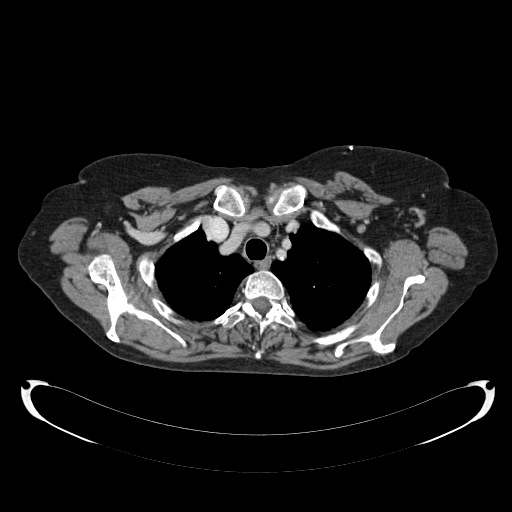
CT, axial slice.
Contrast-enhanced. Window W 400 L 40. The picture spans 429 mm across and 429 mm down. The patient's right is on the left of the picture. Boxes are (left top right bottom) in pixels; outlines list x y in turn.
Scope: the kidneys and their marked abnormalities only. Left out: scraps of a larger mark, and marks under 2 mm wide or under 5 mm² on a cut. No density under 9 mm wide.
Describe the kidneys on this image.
This slice is about 21 cm above the level of the kidney and shows no kidney.